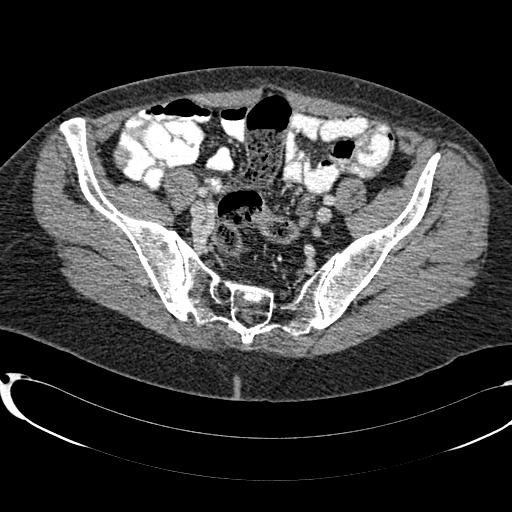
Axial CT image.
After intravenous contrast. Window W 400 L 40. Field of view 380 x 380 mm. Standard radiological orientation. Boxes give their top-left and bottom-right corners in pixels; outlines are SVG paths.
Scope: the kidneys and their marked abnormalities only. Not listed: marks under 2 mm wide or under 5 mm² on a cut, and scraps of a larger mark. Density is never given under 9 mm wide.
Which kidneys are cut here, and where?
The slice lies below the level of the kidneys, by about 6 cm; no kidney tissue is cut.
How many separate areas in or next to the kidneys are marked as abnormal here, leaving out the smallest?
None.